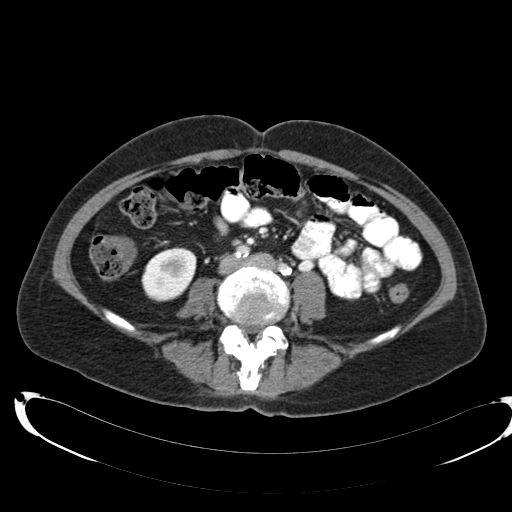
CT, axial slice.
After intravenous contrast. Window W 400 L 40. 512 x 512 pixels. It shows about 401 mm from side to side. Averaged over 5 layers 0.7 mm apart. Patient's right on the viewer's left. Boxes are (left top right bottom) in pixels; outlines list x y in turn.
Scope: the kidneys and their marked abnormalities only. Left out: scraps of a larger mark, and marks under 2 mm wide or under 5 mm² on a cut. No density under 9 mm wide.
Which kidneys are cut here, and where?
Right kidney tissue: outline (177 248 184 248 194 254 191 254 194 255 196 258 194 276 193 274 188 284 177 296 170 299 159 299 151 295 146 290 144 285 144 277 147 273 148 266 152 260 159 255 159 253), cut through its lower pole. No left kidney on this image.
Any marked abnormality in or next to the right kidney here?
No. The right kidney shows no marked focal lesion here.
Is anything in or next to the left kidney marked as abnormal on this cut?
No.